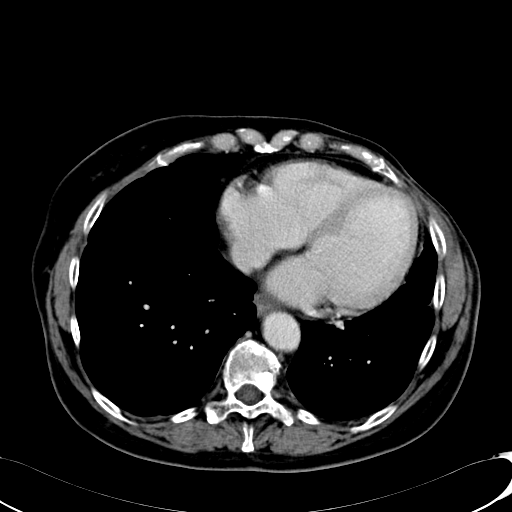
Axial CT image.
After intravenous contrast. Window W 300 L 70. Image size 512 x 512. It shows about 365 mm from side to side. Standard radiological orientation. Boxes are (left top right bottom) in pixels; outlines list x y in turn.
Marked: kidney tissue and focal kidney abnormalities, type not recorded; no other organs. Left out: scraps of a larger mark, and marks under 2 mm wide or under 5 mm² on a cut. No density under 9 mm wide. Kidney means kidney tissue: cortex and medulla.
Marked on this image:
This slice is roughly 5 cm above the level of the kidneys and shows no kidney.